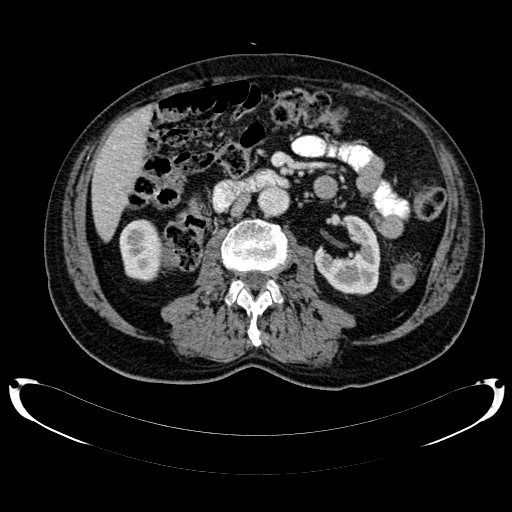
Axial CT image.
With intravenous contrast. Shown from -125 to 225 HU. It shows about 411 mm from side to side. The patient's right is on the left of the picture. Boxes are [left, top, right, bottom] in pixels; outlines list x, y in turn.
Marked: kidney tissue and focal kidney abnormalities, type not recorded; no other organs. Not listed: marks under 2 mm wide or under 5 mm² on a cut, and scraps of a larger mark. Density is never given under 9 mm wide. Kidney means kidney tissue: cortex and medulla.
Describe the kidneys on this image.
Right kidney tissue: [117, 218, 162, 283]. Left kidney tissue: [313, 214, 383, 296]; the slice crosses its interpolar region.
No focal lesion is recorded in either kidney on this cut.